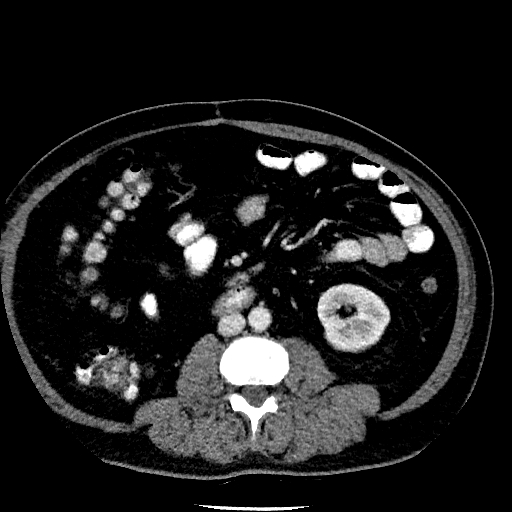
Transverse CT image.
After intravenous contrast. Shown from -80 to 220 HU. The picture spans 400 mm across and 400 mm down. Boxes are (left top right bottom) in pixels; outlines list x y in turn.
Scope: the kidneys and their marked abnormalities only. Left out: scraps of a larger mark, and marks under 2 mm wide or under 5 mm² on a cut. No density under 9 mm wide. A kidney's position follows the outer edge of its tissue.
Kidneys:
The right renal fossa holds no kidney. Left kidney tissue: outline (344 284 362 286 362 288 376 295 383 302 389 312 389 322 377 341 361 349 339 349 332 345 327 339 325 328 318 316 318 304 320 302 321 296 329 289), cut through its lower pole.
No abnormality is recorded in the left kidney on this cut.